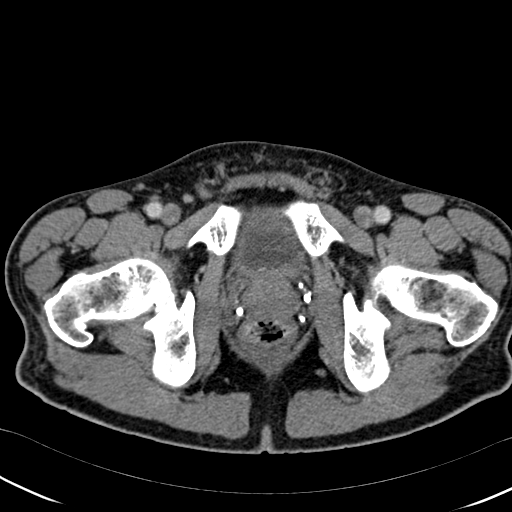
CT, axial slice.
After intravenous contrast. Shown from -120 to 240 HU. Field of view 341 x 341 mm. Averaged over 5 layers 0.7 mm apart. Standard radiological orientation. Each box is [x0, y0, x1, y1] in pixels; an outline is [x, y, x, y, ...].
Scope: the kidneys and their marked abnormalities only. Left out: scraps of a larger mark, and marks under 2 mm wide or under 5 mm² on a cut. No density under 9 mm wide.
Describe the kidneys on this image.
No kidney is on this slice, which lies roughly 20 cm below the level of the kidneys.